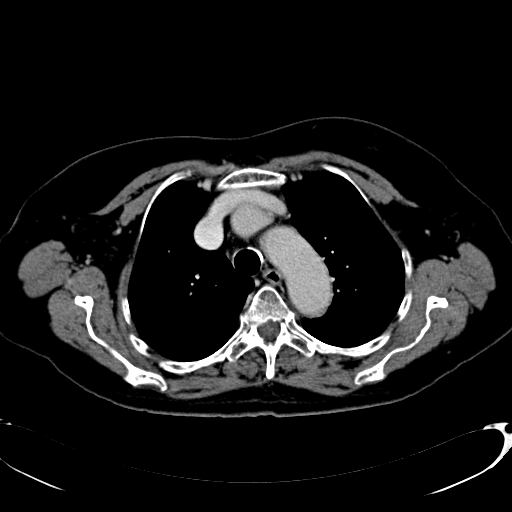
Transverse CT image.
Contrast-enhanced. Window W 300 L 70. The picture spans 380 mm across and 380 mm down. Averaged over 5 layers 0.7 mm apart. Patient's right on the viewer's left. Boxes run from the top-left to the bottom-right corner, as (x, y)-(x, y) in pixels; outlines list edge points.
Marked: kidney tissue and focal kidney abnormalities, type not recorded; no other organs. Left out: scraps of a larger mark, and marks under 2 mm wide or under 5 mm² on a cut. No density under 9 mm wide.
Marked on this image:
The slice lies above the level of the kidneys, by about 21 cm; no kidney tissue is cut.